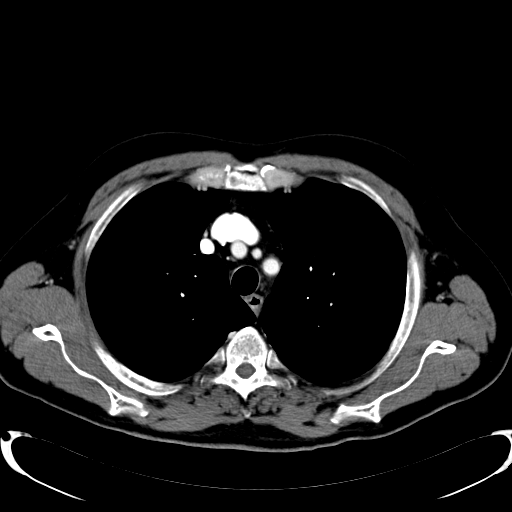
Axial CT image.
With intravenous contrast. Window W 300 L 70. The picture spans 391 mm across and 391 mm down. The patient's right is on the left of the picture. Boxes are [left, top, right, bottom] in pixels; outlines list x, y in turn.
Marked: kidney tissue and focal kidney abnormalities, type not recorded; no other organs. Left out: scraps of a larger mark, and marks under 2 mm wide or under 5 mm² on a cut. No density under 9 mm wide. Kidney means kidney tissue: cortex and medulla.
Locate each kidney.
This slice is roughly 25 cm above the level of the kidney and shows no kidney.
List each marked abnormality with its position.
None.